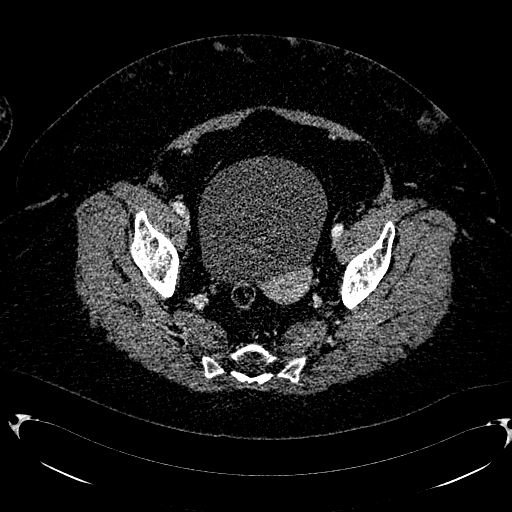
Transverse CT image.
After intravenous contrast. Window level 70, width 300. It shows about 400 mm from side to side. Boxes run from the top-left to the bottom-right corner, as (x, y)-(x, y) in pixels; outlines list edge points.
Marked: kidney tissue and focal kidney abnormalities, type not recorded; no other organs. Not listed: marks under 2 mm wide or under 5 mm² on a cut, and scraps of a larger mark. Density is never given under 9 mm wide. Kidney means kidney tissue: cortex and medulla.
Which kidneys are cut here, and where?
The slice lies below the level of the kidneys, by roughly 9 cm; no kidney tissue is cut.
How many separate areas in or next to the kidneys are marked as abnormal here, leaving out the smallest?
None.